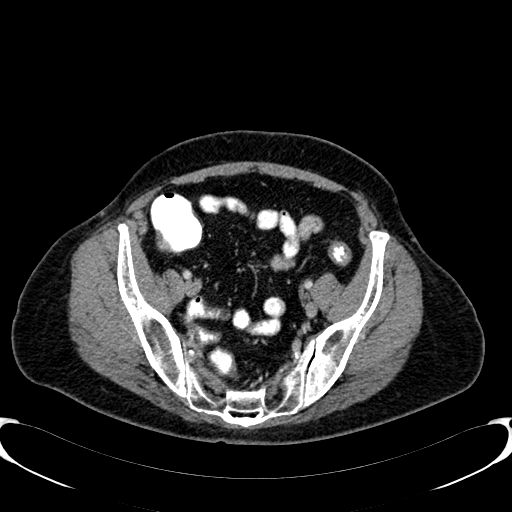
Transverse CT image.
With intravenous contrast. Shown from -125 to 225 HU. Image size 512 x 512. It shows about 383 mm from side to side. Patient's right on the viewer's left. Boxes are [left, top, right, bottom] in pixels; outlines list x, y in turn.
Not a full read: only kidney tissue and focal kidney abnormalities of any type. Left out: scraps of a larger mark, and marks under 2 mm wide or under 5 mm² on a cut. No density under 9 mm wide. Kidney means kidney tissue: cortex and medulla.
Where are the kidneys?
No kidney is on this slice, which lies about 9 cm below the level of the kidneys.
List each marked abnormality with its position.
None.